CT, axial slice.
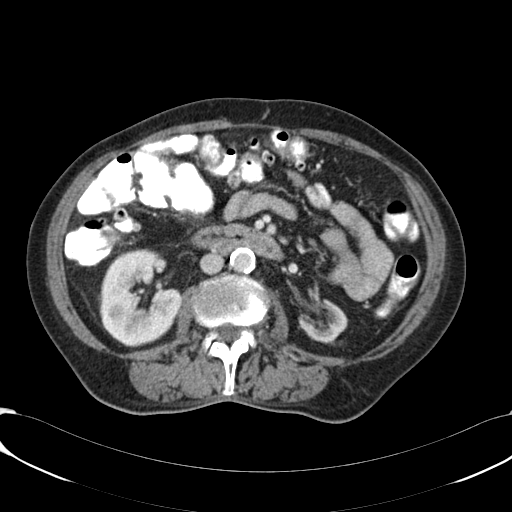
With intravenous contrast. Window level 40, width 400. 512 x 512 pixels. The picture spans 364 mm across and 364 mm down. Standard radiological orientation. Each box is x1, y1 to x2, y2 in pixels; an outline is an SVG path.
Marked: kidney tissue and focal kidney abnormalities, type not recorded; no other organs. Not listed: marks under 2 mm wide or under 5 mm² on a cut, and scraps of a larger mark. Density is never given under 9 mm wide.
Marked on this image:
Right kidney tissue: outline M133 252H153L159 257L160 261L157 264V267L154 269L153 276L149 283L144 284L141 281H138L135 285H133L130 288V291L138 299L136 303L138 308L147 312L150 309L155 295L161 291L174 290L177 291L182 297V301L178 307L177 315L170 329L166 331L160 338L138 346L123 344L110 334L104 327L101 313L102 289L110 266L122 255Z, at the level of its mid portion. Left kidney tissue: outline M324 300L331 301L333 305H336L341 309L347 318L348 323L345 329L332 342L315 341L302 328L301 329L299 324V316L301 317L306 316L307 321L309 317L311 326V323L314 324L328 323L329 322L328 309L327 308V309L325 316V311L323 307L321 309L320 306V302L322 304L323 305L324 304Z.
No focal abnormality is recorded in either kidney on this cut.